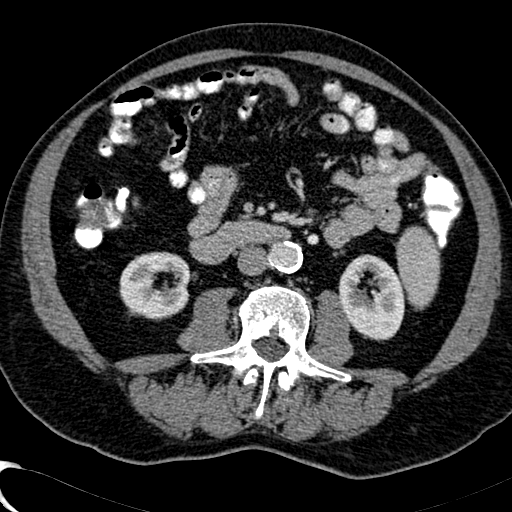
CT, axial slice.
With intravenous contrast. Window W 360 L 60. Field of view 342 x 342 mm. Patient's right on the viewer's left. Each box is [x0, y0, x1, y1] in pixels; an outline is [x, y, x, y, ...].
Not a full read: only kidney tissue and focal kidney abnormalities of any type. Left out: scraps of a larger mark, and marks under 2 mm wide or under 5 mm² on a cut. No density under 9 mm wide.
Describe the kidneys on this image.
The right renal parenchyma is at [118, 250, 192, 321], at the level of its lower third. Left kidney [336, 253, 406, 342].
No focal abnormality is marked in either kidney on this image.